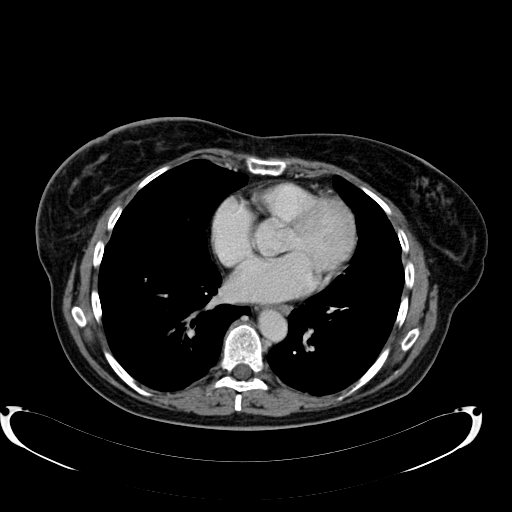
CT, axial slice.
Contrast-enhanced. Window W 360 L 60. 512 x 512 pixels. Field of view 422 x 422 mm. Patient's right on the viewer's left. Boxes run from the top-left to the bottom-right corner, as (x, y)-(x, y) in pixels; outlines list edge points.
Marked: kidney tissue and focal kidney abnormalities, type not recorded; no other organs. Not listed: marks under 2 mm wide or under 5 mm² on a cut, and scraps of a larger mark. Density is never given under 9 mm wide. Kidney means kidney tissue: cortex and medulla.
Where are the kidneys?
No kidney is on this slice, which lies about 9 cm above the level of the kidneys.
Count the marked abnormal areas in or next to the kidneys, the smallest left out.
None.